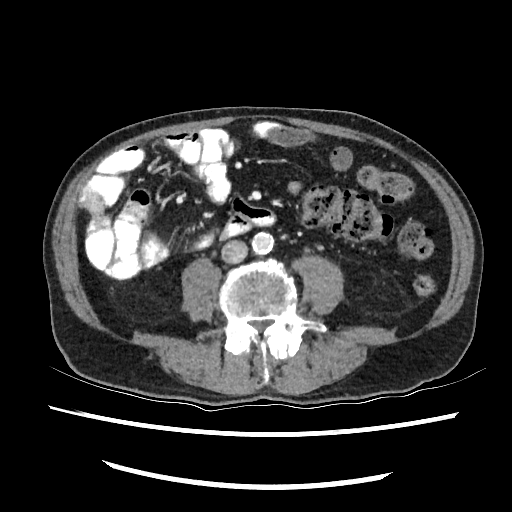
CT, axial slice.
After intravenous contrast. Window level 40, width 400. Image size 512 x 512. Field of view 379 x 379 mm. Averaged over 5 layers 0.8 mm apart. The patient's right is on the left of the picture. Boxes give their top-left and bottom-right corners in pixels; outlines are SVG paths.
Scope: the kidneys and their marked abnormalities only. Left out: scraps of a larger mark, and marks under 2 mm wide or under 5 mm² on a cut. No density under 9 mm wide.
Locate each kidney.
This slice is less than 3 cm below the level of the kidneys and shows no kidney.
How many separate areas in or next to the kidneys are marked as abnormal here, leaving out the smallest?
None.